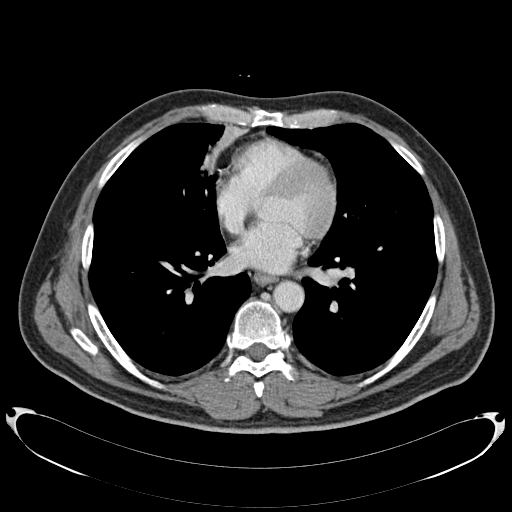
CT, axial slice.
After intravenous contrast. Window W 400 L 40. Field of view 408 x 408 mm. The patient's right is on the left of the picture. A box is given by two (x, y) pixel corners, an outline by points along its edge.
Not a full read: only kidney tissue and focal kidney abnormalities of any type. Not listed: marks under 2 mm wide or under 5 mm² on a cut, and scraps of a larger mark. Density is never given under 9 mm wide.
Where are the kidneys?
No kidney is on this slice, which lies about 14 cm above the level of the kidneys.
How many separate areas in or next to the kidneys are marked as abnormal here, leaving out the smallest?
None.